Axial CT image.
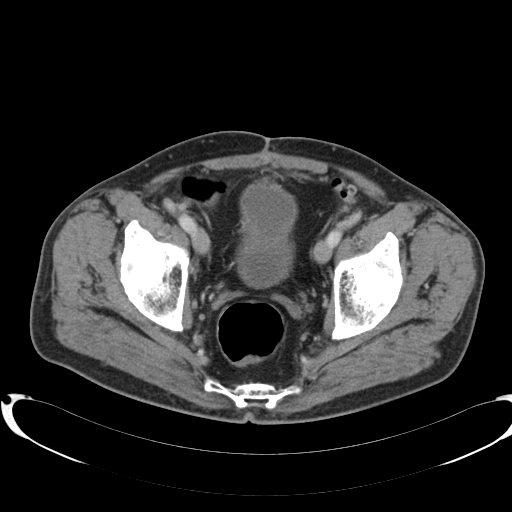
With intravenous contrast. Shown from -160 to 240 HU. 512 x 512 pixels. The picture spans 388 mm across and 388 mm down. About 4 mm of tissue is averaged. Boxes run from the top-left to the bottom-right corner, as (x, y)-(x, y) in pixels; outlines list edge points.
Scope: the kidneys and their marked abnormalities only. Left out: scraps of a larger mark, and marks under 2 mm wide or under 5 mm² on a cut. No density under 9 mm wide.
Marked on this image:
The slice lies below the level of the kidneys, by about 12 cm; no kidney tissue is cut.